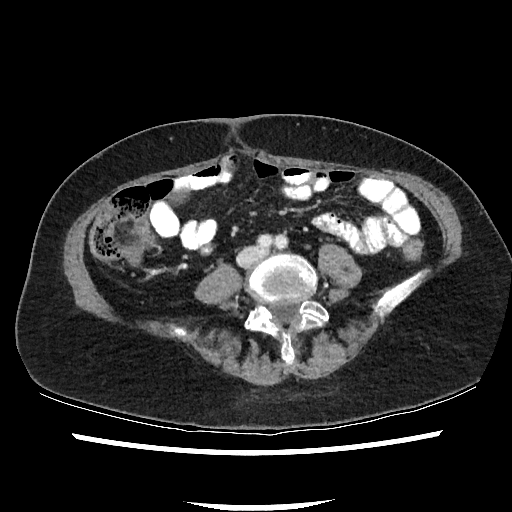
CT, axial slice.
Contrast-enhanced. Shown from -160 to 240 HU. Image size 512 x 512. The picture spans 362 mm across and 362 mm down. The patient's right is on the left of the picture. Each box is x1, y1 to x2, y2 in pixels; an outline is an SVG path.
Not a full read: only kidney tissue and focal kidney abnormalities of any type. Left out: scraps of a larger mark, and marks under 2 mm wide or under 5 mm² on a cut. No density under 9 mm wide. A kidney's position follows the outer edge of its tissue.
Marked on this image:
The slice lies below the level of the kidneys, by less than 3 cm; no kidney tissue is cut.